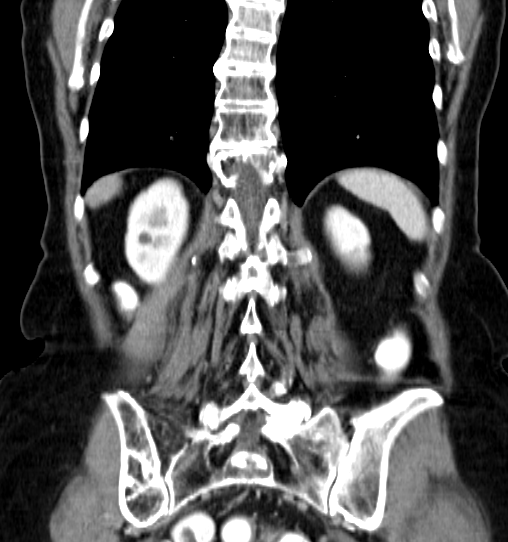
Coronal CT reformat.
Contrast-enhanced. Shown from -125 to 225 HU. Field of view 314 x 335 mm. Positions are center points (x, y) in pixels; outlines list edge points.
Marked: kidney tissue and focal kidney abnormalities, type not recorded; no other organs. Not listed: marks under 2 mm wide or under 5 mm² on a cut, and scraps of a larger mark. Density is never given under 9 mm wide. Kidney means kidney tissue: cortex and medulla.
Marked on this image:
Right kidney tissue: outline (162, 180) (168, 180) (181, 189) (182, 195) (187, 202) (189, 222) (187, 225) (187, 231) (182, 245) (177, 252) (175, 261) (170, 270) (166, 274) (166, 277) (161, 282) (148, 283) (141, 280) (137, 274) (131, 269) (127, 260) (125, 244) (128, 230) (128, 220) (130, 209) (136, 199) (148, 188). Left kidney tissue: outline (334, 207) (340, 207) (356, 217) (363, 223) (368, 231) (370, 236) (369, 260) (365, 266) (351, 266) (338, 254) (338, 252) (331, 242) (327, 230) (327, 215) (329, 211).
| Finding and side | Description | Size on this cut | Attenuation | Position |
|---|---|---|---|---|
| lesion, right kidney | mid portion | 0.9 x 0.8 cm | - | center (145, 238) |
No focal abnormality is marked in the left kidney on this image.